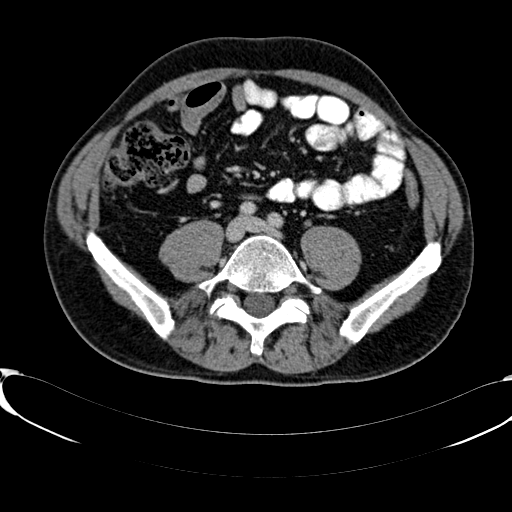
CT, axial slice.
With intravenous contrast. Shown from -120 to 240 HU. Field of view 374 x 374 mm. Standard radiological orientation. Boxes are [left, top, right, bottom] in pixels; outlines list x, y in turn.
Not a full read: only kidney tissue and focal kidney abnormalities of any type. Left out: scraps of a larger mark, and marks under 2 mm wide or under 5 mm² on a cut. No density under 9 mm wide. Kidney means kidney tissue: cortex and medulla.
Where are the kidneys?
No kidney is on this slice, which lies about 5 cm below the level of the kidneys.
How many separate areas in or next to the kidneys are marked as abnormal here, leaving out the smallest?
None.